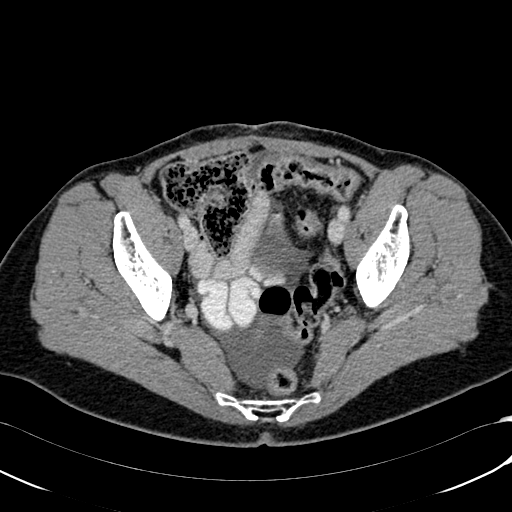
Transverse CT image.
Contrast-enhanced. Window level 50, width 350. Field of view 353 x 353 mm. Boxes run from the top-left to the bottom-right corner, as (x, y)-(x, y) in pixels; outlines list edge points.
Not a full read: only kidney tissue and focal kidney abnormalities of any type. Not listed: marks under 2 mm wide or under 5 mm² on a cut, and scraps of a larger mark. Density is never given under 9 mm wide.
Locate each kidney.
This slice is roughly 12 cm below the level of the kidneys and shows no kidney.
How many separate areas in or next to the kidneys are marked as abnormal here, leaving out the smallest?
None.